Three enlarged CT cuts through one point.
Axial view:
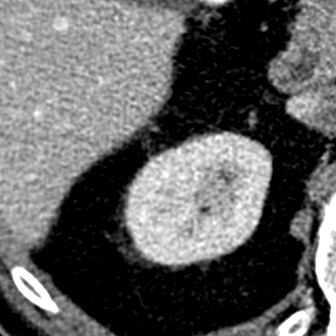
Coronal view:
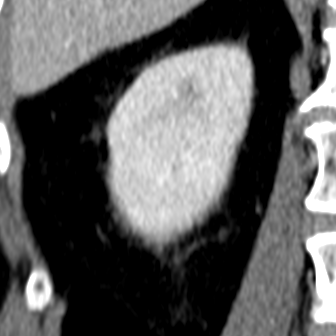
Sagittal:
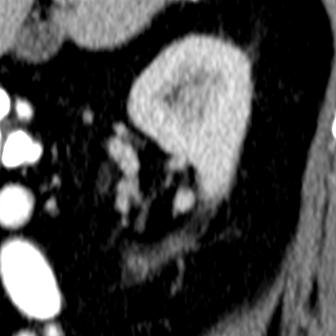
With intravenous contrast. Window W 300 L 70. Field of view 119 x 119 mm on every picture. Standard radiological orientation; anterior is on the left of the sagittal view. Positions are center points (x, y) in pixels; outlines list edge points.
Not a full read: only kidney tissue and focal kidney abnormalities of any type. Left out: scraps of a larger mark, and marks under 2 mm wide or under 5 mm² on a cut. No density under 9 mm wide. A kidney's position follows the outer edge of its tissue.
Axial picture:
Right kidney tissue: outline (222, 132) (229, 132) (231, 136) (242, 136) (253, 141) (254, 144) (259, 145) (264, 152) (270, 156) (270, 164) (272, 166) (270, 173) (270, 188) (268, 190) (268, 196) (263, 201) (261, 218) (259, 222) (255, 224) (251, 236) (244, 243) (239, 244) (235, 248) (231, 248) (229, 252) (209, 256) (206, 260) (191, 261) (185, 267) (157, 265) (155, 261) (148, 260) (147, 257) (139, 251) (137, 245) (133, 243) (133, 233) (129, 227) (129, 197) (131, 195) (133, 181) (143, 173) (146, 166) (151, 163) (155, 157) (169, 153) (171, 149) (184, 145) (189, 140) (195, 140) (205, 136) (220, 136); the slice crosses its upper pole.
No focal abnormality is recorded in the right kidney on this cut.
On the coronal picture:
Right kidney tissue: outline (212, 47) (239, 50) (245, 53) (251, 66) (252, 73) (251, 113) (225, 186) (216, 203) (208, 213) (177, 241) (168, 243) (164, 246) (158, 246) (142, 237) (128, 223) (114, 203) (107, 146) (108, 126) (112, 121) (117, 105) (147, 69) (180, 52) (205, 50).
No focal abnormality is marked in the right kidney on this image.
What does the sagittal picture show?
Right kidney tissue: outline (189, 34) (216, 35) (223, 42) (228, 43) (234, 51) (239, 52) (247, 61) (250, 69) (251, 109) (235, 169) (226, 191) (214, 203) (208, 205) (204, 203) (205, 194) (200, 183) (197, 169) (159, 148) (156, 142) (147, 133) (140, 130) (139, 126) (131, 118) (130, 113) (131, 93) (138, 78) (141, 77) (174, 43) (180, 42).
The right kidney shows no marked focal abnormality here.